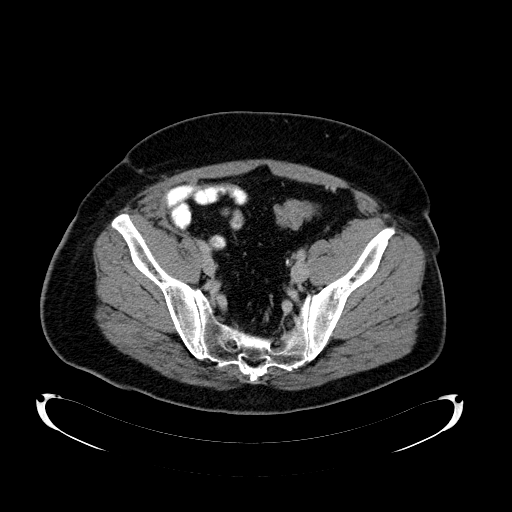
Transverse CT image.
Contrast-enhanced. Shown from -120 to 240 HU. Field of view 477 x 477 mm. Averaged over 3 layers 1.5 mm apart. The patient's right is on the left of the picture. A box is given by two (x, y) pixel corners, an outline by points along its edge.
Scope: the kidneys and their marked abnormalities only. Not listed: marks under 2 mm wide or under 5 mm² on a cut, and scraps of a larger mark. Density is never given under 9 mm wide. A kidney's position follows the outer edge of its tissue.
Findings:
This slice is about 13 cm below the level of the kidneys and shows no kidney.